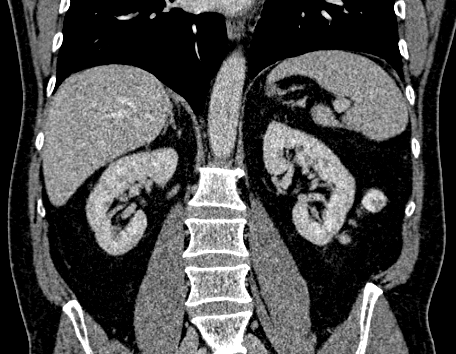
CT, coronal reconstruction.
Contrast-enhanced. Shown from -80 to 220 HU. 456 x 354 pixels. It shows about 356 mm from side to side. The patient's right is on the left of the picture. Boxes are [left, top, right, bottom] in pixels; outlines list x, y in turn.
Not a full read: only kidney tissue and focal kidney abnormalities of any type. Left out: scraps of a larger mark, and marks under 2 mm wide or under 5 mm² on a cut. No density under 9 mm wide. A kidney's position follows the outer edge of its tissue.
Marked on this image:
Right kidney [84, 149, 180, 258]. Left kidney tissue: [262, 122, 357, 248].
No focal abnormality is marked in either kidney on this image.